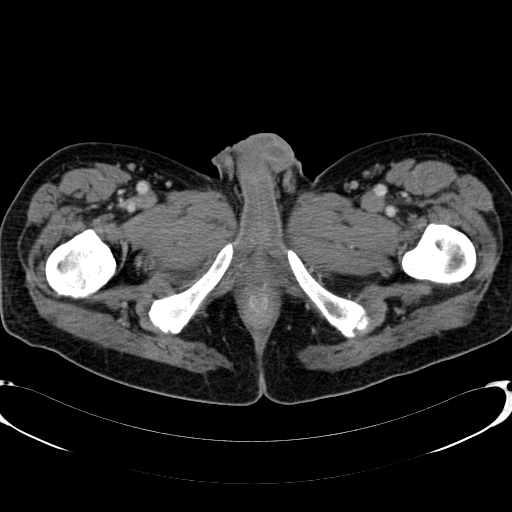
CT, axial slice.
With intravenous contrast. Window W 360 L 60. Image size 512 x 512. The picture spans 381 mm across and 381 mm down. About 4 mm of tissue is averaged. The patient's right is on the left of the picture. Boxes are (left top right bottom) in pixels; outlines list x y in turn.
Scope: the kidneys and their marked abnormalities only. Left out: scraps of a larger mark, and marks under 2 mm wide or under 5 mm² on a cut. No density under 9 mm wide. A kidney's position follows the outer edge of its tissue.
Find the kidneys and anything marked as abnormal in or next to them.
This slice is about 25 cm below the level of the kidneys and shows no kidney.